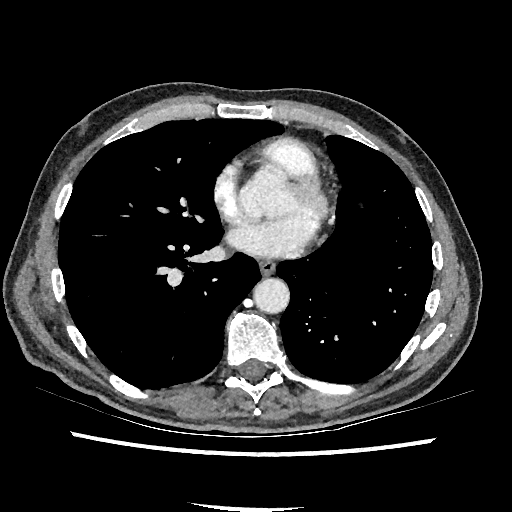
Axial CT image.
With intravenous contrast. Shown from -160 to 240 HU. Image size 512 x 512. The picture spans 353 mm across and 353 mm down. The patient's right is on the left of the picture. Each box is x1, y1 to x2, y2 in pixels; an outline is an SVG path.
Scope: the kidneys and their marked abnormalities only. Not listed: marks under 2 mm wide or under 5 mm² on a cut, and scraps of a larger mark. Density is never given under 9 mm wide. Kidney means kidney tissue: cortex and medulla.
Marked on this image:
This slice is about 8 cm above the level of the kidneys and shows no kidney.